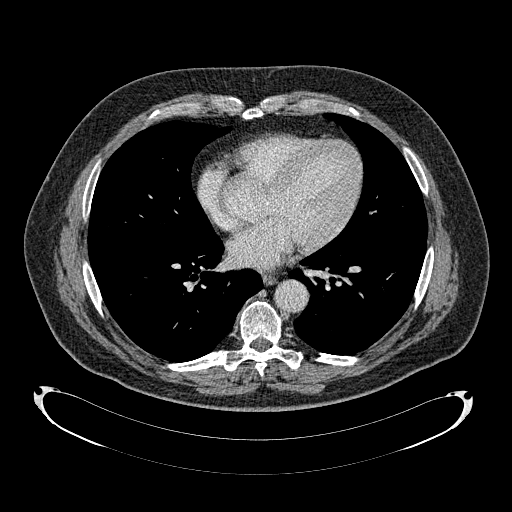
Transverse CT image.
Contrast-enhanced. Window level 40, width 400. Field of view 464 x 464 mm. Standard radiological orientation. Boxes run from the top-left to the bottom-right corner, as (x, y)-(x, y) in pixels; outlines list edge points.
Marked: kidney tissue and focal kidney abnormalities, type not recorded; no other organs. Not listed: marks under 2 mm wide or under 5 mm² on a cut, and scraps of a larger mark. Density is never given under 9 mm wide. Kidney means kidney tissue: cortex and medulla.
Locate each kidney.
This slice is about 11 cm above the level of the kidneys and shows no kidney.
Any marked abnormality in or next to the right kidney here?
No.
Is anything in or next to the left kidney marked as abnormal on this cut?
No.